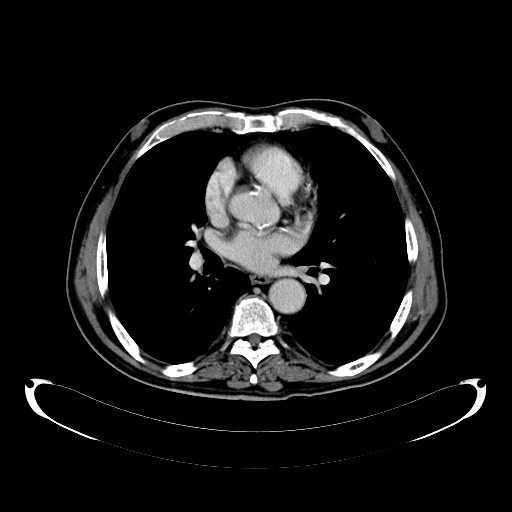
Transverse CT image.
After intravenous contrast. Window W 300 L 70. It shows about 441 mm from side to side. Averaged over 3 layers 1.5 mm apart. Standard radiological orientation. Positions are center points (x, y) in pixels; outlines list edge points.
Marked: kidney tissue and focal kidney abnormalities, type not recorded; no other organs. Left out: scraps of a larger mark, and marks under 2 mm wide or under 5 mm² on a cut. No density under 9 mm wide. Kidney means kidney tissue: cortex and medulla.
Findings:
No kidney is on this slice, which lies roughly 12 cm above the level of the kidneys.